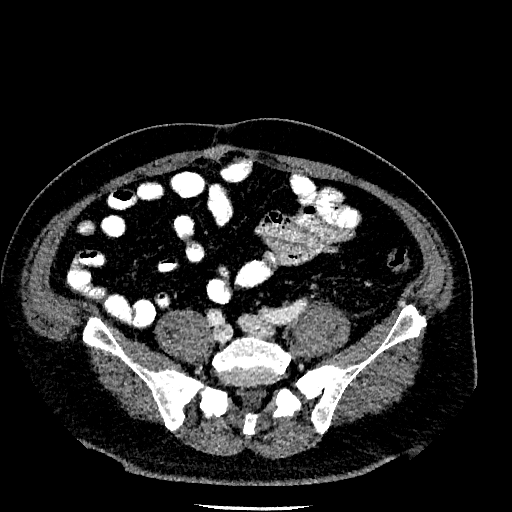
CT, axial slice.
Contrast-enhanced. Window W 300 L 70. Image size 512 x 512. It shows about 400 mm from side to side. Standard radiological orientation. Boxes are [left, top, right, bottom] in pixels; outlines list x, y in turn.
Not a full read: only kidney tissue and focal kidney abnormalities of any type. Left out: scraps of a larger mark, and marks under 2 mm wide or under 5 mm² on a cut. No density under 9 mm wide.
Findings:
No kidney is on this slice, which lies roughly 4 cm below the level of the kidney.